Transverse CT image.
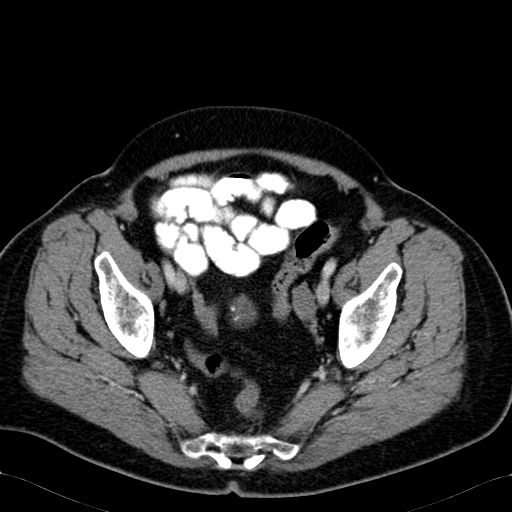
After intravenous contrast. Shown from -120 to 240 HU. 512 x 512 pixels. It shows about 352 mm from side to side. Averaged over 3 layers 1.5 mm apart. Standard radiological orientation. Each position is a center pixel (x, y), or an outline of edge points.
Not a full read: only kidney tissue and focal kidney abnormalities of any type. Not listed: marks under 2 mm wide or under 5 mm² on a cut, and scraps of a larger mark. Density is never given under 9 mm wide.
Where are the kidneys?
No kidney is on this slice, which lies roughly 12 cm below the level of the kidney.
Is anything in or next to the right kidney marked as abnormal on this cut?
No.
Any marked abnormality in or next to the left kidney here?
No.